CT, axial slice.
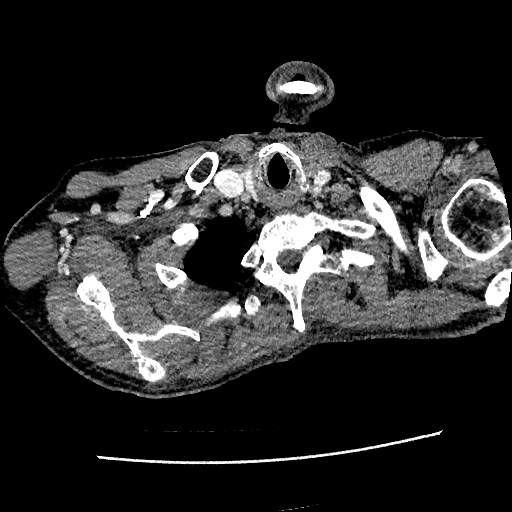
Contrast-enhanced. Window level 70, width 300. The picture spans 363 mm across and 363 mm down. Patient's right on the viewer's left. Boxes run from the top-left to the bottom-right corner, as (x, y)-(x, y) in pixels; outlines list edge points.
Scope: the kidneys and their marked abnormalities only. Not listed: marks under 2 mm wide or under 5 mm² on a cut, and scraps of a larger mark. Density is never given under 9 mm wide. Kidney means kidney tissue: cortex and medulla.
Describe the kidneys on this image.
No kidney is on this slice, which lies roughly 22 cm above the level of the kidneys.